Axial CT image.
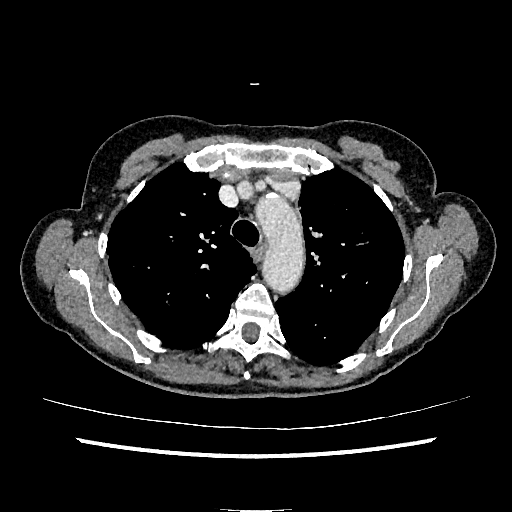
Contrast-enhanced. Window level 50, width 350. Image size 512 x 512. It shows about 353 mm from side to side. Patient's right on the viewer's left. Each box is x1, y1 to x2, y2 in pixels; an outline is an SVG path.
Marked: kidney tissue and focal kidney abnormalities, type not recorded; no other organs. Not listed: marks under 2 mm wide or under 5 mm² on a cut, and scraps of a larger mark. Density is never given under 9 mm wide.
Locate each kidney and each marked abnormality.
No kidney is on this slice, which lies roughly 19 cm above the level of the kidneys.